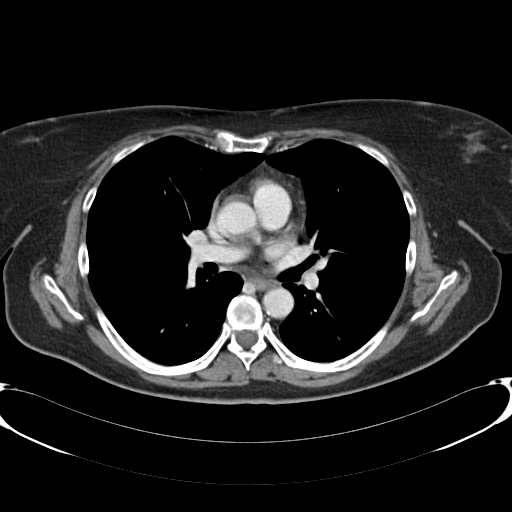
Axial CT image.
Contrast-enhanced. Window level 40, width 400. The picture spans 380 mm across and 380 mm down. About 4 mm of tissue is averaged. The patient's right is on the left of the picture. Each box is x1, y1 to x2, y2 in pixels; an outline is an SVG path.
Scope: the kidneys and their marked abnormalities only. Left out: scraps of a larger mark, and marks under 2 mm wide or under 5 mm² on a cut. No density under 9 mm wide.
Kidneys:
No kidney is on this slice, which lies about 15 cm above the level of the kidney.